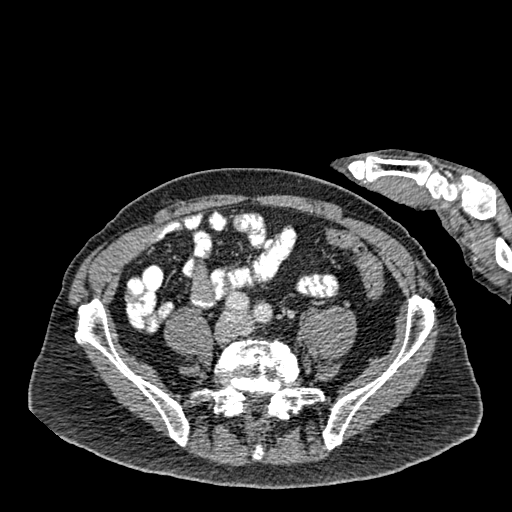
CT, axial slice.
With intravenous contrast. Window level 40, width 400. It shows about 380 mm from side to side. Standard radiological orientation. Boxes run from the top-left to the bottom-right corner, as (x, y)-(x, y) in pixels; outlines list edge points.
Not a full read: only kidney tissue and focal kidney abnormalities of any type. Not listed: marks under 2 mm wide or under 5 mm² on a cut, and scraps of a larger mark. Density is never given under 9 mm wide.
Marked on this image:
This slice is roughly 3 cm below the level of the kidney and shows no kidney.